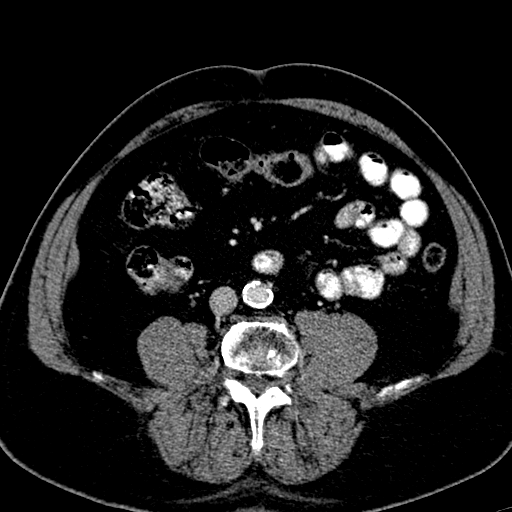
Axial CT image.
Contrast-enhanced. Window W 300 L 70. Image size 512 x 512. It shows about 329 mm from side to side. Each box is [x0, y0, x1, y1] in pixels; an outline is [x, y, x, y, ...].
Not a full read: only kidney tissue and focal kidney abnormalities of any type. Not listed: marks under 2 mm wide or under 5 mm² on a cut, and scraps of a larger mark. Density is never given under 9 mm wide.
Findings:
No kidney is on this slice, which lies less than 3 cm below the level of the kidneys.